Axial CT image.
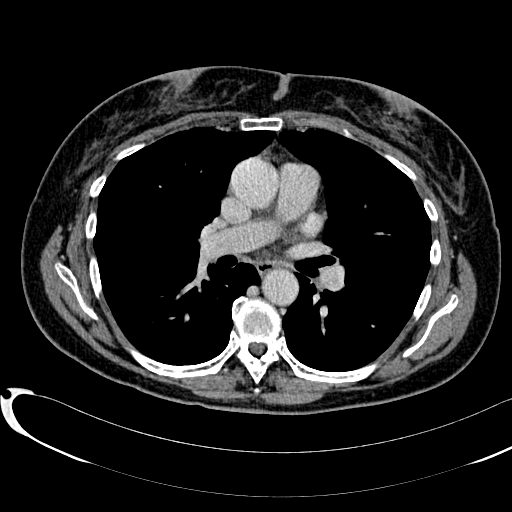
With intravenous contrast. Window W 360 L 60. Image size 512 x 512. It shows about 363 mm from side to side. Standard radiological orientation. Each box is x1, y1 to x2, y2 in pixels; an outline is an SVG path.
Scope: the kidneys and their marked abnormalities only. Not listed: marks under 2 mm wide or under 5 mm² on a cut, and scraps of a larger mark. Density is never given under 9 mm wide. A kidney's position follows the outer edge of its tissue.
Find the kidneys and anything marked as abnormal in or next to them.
This slice is about 14 cm above the level of the kidneys and shows no kidney.